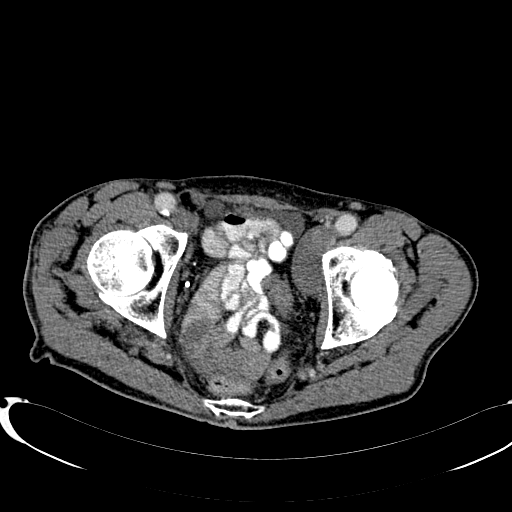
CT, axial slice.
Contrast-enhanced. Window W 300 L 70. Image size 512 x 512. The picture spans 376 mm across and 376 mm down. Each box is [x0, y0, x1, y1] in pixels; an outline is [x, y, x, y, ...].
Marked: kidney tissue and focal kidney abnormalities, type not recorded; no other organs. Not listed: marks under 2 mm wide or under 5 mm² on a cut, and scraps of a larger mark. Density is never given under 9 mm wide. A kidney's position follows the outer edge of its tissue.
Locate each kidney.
No kidney is on this slice, which lies about 17 cm below the level of the kidneys.
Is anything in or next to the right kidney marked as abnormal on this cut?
No.
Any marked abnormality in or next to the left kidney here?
No.